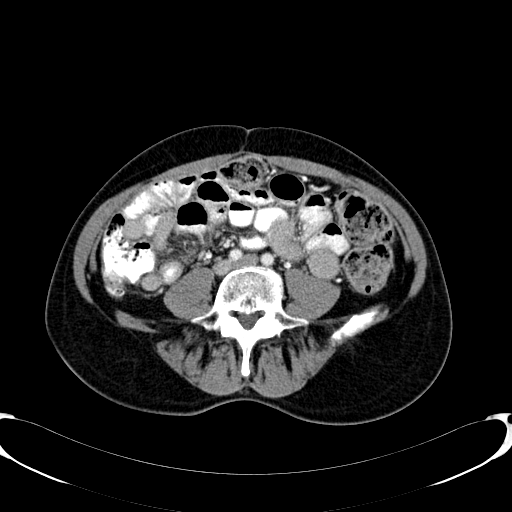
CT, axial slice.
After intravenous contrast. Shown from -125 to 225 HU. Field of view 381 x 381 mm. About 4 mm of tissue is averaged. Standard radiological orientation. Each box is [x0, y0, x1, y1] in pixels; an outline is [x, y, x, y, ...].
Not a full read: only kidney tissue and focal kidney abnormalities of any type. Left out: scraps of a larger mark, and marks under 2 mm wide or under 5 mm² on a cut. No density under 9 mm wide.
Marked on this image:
This slice is about 4 cm below the level of the kidneys and shows no kidney.